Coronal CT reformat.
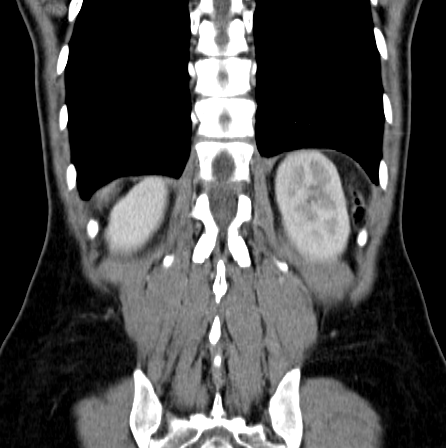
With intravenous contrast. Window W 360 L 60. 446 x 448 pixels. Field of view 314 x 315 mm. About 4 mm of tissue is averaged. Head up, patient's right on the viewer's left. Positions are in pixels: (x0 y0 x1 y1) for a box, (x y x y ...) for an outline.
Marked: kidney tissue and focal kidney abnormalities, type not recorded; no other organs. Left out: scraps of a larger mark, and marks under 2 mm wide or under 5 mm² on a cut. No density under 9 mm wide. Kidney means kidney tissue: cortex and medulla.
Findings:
Right kidney tissue: outline (146 178 160 178 163 179 166 183 168 189 168 197 166 200 166 206 162 218 150 238 143 245 137 248 132 248 130 250 121 250 118 248 114 248 109 243 108 240 110 224 109 217 111 212 116 204 124 198 134 186). Left kidney tissue: outline (314 151 323 154 332 162 336 168 345 195 346 208 350 222 349 239 343 254 339 258 336 258 330 262 314 262 312 259 302 254 298 247 288 236 276 198 276 177 281 161 295 154).
No focal abnormality is marked in either kidney on this image.